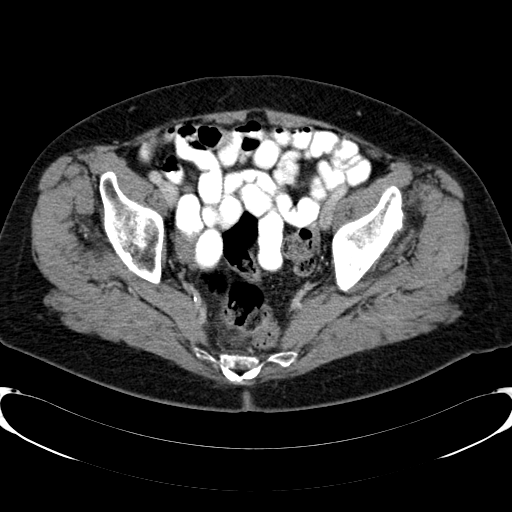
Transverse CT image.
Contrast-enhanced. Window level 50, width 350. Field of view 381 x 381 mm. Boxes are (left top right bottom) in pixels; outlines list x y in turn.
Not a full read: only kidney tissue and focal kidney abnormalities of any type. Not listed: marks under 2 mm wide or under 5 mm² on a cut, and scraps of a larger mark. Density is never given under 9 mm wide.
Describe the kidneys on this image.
No kidney is on this slice, which lies about 10 cm below the level of the kidneys.